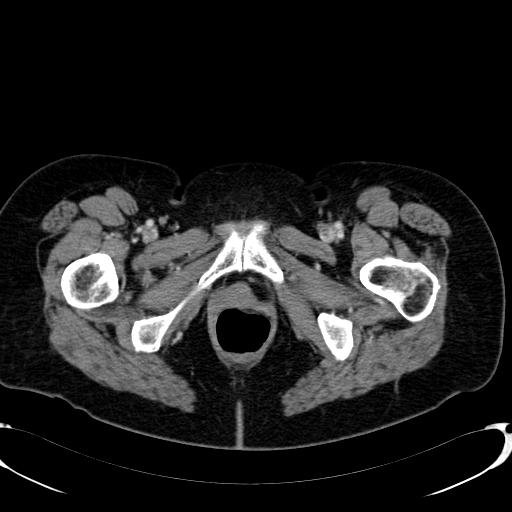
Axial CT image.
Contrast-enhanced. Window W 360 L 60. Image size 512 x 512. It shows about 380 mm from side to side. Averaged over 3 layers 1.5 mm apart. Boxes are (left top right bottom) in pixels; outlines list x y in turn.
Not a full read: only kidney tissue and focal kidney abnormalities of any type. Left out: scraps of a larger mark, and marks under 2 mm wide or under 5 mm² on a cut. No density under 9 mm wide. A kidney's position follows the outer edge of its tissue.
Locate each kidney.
No kidney is on this slice, which lies roughly 19 cm below the level of the kidneys.
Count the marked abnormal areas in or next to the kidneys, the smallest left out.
None.